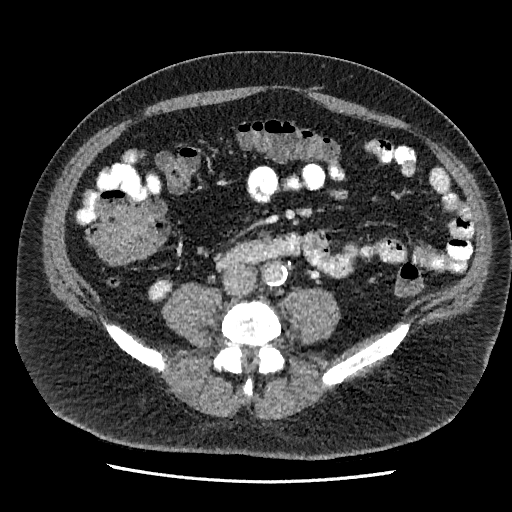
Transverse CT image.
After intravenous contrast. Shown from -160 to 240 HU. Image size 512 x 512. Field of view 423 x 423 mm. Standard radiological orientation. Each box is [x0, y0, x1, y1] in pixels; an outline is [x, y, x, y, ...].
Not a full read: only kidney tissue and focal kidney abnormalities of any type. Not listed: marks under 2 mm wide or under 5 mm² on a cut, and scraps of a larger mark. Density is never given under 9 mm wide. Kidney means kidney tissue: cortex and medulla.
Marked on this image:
The right renal parenchyma is at [146, 277, 175, 303], cut through its lower pole. This cut lies at the very end of the left kidney.
No focal abnormality is marked in the right kidney on this image.